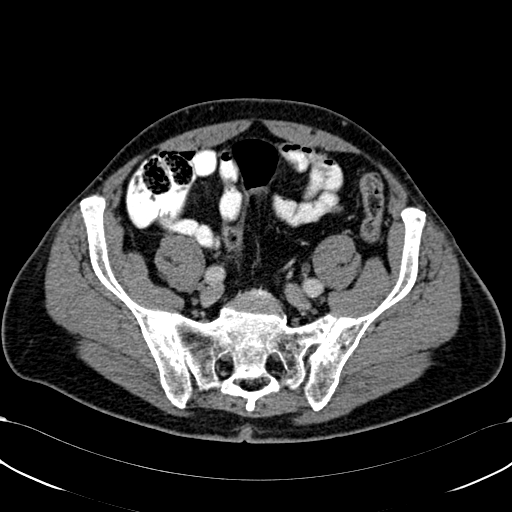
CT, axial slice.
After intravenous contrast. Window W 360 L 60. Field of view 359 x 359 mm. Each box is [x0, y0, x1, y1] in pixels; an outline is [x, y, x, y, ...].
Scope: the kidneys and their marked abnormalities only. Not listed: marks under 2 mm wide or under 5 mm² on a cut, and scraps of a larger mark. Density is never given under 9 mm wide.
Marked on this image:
No kidney is on this slice, which lies about 7 cm below the level of the kidneys.